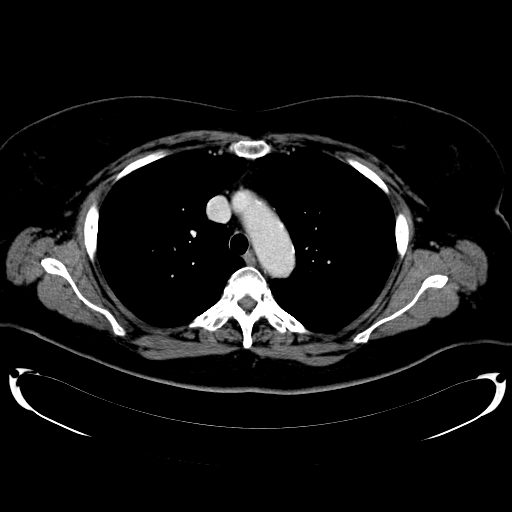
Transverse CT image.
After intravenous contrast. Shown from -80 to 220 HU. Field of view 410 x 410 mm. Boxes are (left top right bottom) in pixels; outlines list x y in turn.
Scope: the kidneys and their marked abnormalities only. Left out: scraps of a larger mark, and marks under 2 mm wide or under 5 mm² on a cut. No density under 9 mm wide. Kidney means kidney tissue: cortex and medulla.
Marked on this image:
The slice lies above the level of the kidney, by roughly 25 cm; no kidney tissue is cut.